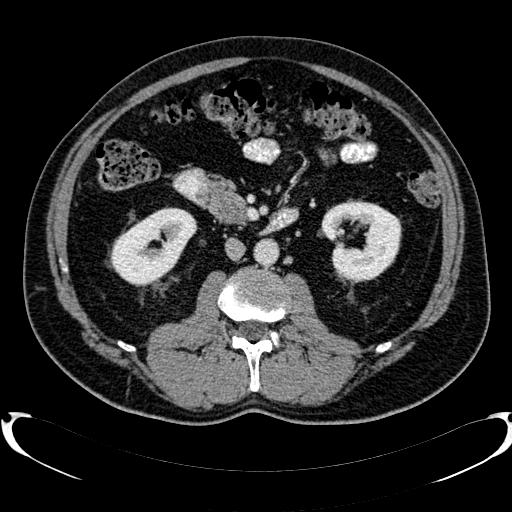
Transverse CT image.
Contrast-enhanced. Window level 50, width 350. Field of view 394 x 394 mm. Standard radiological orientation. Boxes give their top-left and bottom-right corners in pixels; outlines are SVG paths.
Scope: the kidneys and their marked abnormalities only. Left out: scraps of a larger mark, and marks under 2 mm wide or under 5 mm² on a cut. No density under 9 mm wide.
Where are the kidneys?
The right renal parenchyma is at x1=110 y1=206 x2=198 y2=287, cut through its lower pole. The left renal parenchyma is at x1=321 y1=201 x2=402 y2=282.
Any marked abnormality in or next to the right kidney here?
No. No focal abnormality is marked in the right kidney on this image.
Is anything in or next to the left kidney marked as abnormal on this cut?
No. No focal abnormality is marked in the left kidney on this image.